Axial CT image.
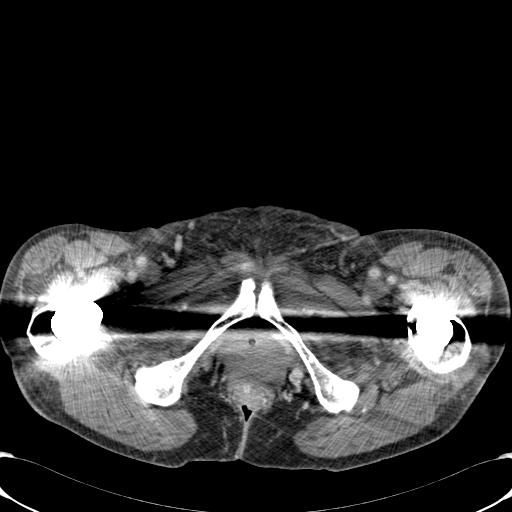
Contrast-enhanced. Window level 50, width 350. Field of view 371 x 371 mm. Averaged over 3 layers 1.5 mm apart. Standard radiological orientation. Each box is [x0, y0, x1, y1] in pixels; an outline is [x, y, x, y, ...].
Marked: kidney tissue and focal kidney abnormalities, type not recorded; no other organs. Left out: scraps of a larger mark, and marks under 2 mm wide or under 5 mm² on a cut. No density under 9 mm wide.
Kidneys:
No kidney is on this slice, which lies roughly 20 cm below the level of the kidneys.